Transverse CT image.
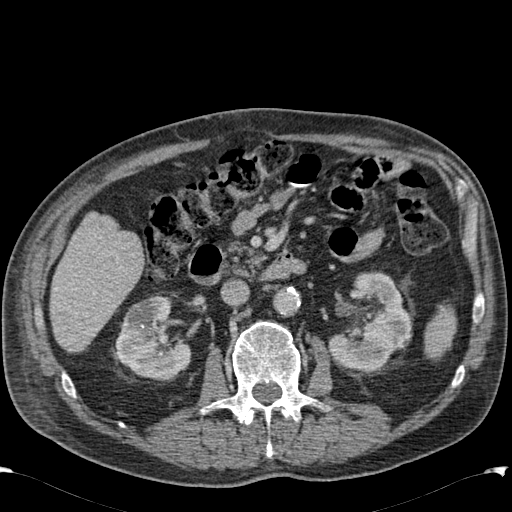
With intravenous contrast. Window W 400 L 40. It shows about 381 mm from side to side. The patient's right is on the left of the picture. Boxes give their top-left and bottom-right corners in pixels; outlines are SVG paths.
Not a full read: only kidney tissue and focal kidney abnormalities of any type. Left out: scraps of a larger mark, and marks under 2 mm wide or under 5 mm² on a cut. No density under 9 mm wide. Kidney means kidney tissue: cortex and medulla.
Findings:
Right kidney tissue: outline M151 296L168 297L171 300V312L169 316L165 320L161 321L157 327V347L160 349H169L181 343L189 345L191 350V359L188 366L174 377L168 379H155L139 376L129 367L122 365L116 352V343L120 333V329L123 326V321L126 314L134 304L138 305L131 314L132 319L136 321L139 325L143 323L145 325L148 324L145 321L148 319L152 311V309L151 306L146 302Z, cut through its middle third. Left kidney tissue: outline M368 273L383 274L395 283L396 288L402 297V306L411 317L412 338L404 341L406 342V344H408L407 347L402 350L394 351L389 360L382 367L375 371L350 370L341 365L340 362L332 355L329 347V340L344 333L351 340L356 342H363L365 340V329L367 324L376 319L383 312V309L385 307L382 301L379 298L376 296H368V294L358 292L354 286L359 275Z; the slice crosses its middle third.
18 by 14 mm lesion of the right kidney, anterior part, at x1=130 y1=301 x2=153 y2=326; about 30 HU inside, lower than the kidney tissue beside it (about 70 HU). Lesion of the left kidney, at x1=403 y1=339 x2=413 y2=343; only its edge is cut here.
Impression: two marked lesions on this image.